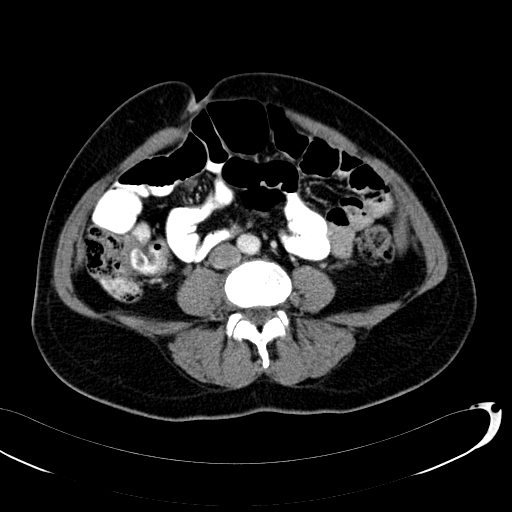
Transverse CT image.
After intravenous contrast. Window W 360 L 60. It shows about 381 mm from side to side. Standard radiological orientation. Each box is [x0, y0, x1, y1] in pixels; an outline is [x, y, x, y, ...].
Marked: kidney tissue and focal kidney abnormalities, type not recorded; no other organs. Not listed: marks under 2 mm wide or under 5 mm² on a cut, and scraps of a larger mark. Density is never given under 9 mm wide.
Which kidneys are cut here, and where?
The slice lies below the level of the kidneys, by less than 3 cm; no kidney tissue is cut.
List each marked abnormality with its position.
None.